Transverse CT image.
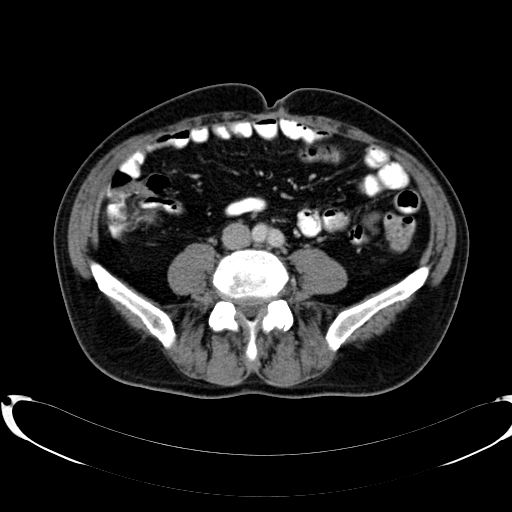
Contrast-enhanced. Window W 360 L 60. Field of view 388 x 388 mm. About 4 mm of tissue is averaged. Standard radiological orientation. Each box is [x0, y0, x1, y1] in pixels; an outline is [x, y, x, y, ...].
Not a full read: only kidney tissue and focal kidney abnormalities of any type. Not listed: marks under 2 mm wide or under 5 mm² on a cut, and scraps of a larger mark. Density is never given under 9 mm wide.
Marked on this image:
This slice is less than 3 cm below the level of the kidneys and shows no kidney.